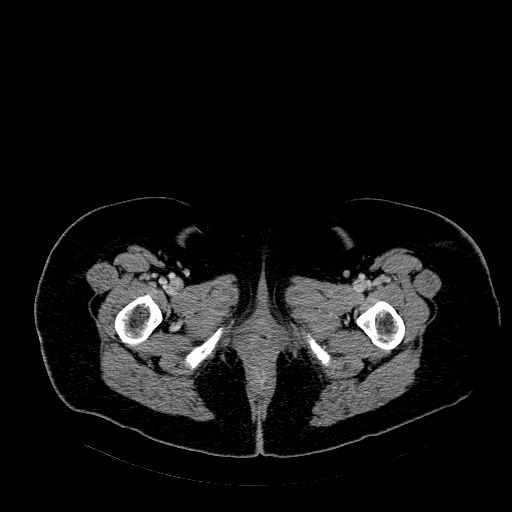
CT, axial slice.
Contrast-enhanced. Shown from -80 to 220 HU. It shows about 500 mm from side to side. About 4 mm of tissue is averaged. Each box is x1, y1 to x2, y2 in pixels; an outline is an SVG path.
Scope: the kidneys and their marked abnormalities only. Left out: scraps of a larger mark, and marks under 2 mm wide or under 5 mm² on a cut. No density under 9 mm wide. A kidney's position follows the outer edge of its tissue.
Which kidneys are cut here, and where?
This slice is roughly 27 cm below the level of the kidneys and shows no kidney.
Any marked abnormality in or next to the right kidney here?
No.
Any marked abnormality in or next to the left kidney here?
No.